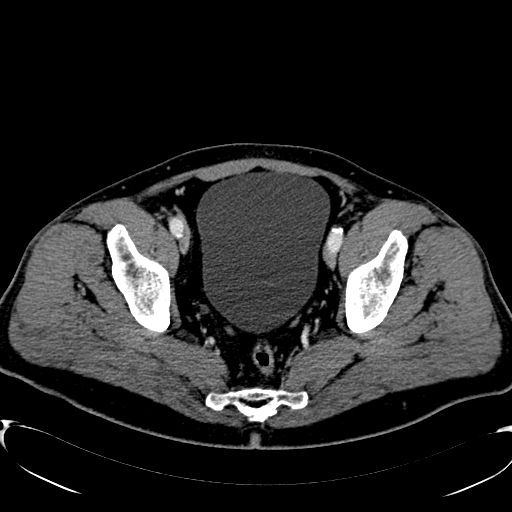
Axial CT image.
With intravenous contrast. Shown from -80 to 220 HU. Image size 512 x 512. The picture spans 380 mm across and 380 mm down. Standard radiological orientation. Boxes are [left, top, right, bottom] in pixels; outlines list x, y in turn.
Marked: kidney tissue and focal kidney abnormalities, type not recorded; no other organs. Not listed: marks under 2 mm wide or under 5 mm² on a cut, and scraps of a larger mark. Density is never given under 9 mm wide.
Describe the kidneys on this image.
The slice lies below the level of the kidney, by roughly 14 cm; no kidney tissue is cut.